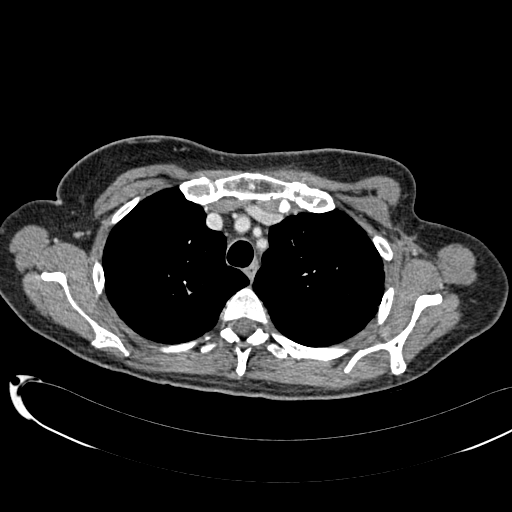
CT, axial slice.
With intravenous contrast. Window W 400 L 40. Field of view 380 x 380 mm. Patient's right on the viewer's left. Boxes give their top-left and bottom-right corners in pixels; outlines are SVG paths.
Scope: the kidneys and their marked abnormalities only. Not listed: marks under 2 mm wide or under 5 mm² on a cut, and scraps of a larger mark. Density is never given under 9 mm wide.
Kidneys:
This slice is about 20 cm above the level of the kidneys and shows no kidney.